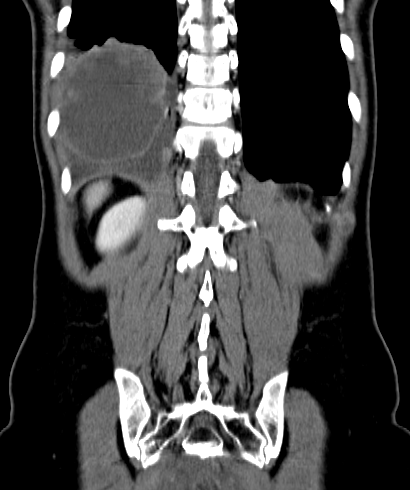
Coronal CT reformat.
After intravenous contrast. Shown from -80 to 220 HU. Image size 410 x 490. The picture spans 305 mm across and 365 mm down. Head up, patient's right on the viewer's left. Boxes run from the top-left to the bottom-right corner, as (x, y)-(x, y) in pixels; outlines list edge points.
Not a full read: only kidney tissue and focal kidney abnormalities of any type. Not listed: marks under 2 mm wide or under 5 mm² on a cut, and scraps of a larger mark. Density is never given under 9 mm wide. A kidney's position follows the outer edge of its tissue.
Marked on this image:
Right kidney tissue: outline (132, 197) (142, 198) (142, 202) (144, 204) (138, 224) (139, 227) (135, 231) (132, 238) (123, 247) (115, 252) (102, 254) (98, 248) (97, 242) (98, 232) (101, 227) (100, 224) (102, 222) (102, 219) (111, 208) (125, 201) (127, 198). No left kidney tissue is outlined on this cut, only the lesion.
[{"finding": "lesion", "kidney": "left", "notes": "seen only at its margin on this cut", "location": "(302, 205)-(319, 225)"}]
No focal abnormality is marked in the right kidney on this image.